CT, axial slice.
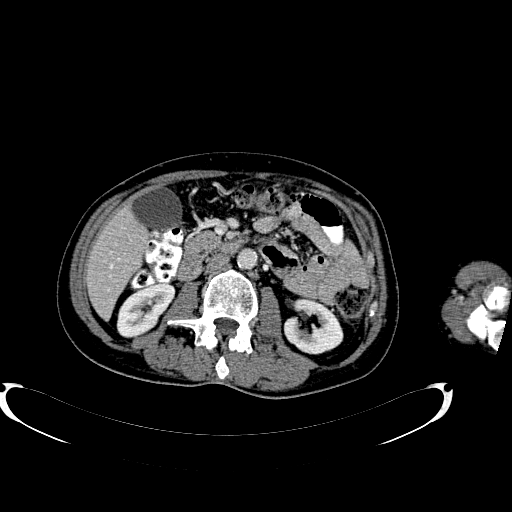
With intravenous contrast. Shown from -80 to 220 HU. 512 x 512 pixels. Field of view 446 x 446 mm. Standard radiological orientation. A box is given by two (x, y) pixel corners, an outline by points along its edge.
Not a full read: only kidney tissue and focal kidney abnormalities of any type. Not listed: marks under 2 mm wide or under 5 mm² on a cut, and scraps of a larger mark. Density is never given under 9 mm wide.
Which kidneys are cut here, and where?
Right kidney (115, 282)-(177, 338). The left renal parenchyma is at (283, 297)-(346, 356), cut through its interpolar region.
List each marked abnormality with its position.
No focal abnormality is marked in either kidney on this image.